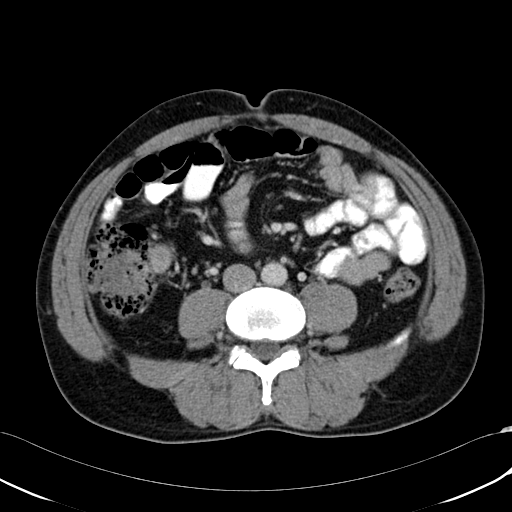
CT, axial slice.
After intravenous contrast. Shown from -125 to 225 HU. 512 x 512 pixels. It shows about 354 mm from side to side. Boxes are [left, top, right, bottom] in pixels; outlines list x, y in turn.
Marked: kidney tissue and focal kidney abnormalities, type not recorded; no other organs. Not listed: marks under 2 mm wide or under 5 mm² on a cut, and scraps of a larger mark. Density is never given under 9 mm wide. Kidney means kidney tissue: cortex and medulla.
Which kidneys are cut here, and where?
This slice is less than 3 cm below the level of the kidneys and shows no kidney.
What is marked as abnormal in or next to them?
None.